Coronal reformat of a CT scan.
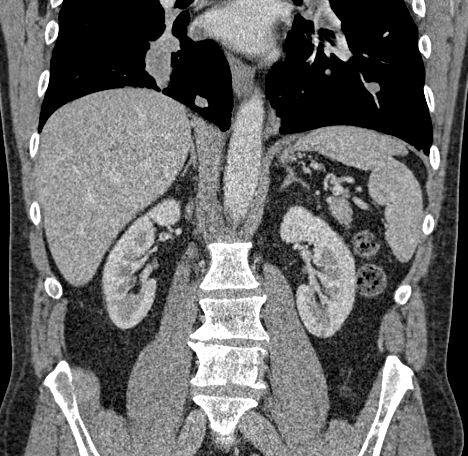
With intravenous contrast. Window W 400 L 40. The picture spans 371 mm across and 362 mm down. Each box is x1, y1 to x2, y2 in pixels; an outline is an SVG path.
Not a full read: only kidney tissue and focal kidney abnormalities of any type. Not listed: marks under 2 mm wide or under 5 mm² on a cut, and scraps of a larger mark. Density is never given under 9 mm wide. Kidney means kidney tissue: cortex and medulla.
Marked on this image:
Right kidney tissue: x1=100 y1=199 x2=182 y2=331. The left renal parenchyma is at x1=277 y1=204 x2=358 y2=340.
Right renal focal abnormality, at x1=108 y1=302 x2=116 y2=307; under 5 mm on this cut.
No focal abnormality is recorded in the left kidney on this cut.